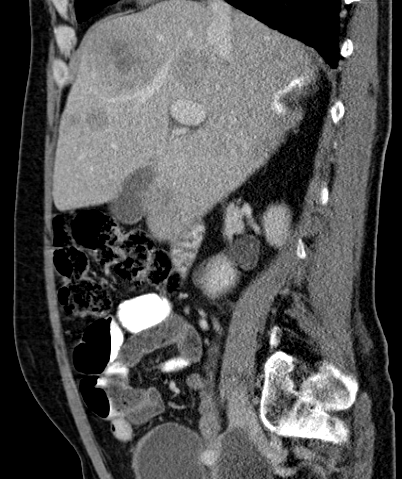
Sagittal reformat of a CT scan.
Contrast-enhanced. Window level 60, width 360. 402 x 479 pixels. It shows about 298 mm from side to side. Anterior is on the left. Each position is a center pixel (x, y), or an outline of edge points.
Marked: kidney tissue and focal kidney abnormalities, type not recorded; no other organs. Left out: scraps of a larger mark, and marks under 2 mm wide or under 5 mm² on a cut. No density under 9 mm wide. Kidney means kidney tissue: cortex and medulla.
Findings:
Right kidney tissue: in two parts, outline (217, 258) (226, 258) (229, 261) (235, 271) (236, 280) (233, 285) (225, 293) (218, 296) (210, 296) (206, 290) (207, 272) (212, 263) and outline (275, 205) (285, 206) (290, 210) (288, 229) (285, 240) (279, 245) (274, 245) (268, 240) (267, 230) (265, 228) (265, 215) (267, 210).
No focal abnormality is marked in the right kidney on this image.